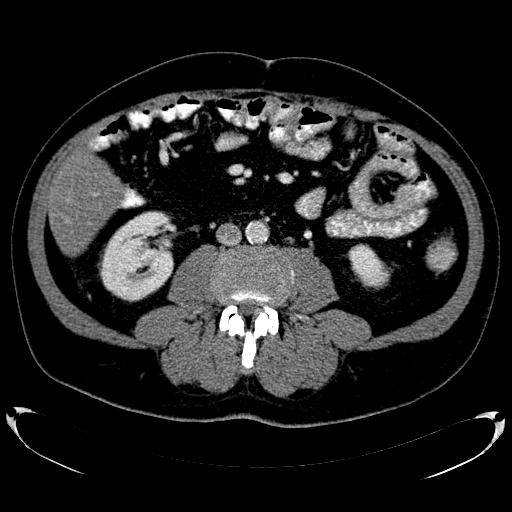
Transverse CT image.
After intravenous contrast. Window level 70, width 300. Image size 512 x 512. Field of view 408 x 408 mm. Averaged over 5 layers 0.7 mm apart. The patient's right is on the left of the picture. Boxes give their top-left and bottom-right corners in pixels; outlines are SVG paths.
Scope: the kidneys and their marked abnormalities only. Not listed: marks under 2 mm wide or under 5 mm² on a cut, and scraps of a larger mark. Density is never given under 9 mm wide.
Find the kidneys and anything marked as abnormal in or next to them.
The right renal parenchyma is at x1=100 y1=210 x2=175 y2=303, at the level of its mid portion. Left kidney tissue: x1=348 y1=243 x2=391 y2=290; the slice crosses its lower pole.
No abnormality is recorded in either kidney on this cut.